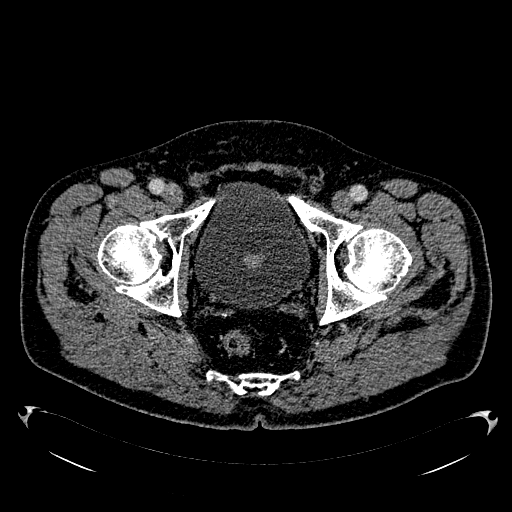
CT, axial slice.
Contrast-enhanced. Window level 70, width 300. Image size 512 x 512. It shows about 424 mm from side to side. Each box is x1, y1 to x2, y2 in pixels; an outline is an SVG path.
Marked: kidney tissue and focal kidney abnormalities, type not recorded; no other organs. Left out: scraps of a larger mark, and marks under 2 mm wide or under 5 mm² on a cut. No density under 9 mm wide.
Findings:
This slice is about 17 cm below the level of the kidney and shows no kidney.